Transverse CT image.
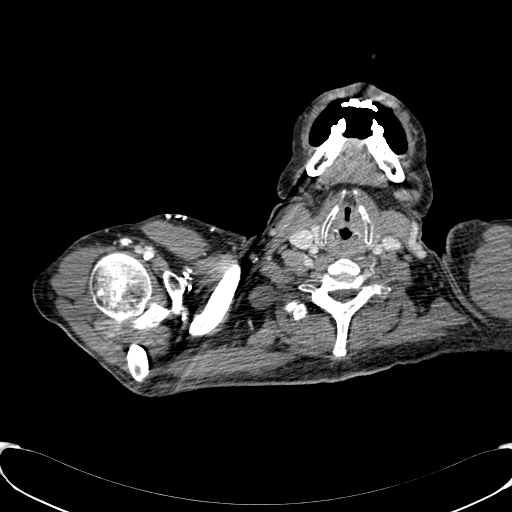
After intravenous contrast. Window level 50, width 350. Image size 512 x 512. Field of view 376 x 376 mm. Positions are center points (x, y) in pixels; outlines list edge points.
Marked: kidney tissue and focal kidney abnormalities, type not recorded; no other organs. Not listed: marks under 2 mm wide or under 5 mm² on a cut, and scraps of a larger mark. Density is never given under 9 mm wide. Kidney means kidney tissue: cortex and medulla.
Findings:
This slice is about 27 cm above the level of the kidneys and shows no kidney.